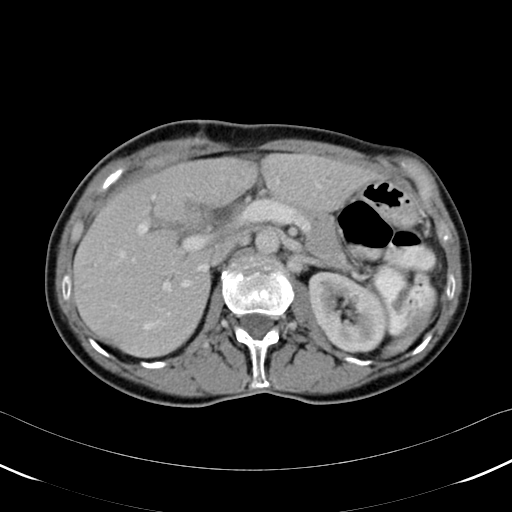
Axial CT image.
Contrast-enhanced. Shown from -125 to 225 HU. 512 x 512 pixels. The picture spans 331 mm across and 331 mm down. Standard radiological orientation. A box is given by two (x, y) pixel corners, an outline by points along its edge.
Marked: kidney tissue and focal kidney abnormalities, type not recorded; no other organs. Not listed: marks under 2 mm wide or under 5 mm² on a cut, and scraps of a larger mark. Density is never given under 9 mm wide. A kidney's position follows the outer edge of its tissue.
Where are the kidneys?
The right kidney is not seen on this cut. Left kidney (307, 270)-(387, 354).
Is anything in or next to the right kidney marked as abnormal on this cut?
No.
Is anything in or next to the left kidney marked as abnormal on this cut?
No. No focal abnormality is marked in the left kidney on this image.